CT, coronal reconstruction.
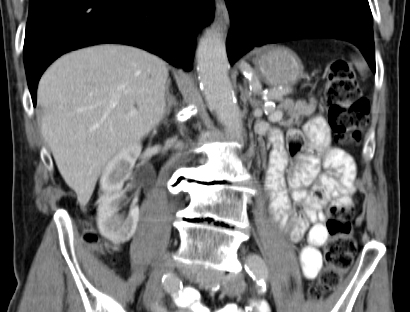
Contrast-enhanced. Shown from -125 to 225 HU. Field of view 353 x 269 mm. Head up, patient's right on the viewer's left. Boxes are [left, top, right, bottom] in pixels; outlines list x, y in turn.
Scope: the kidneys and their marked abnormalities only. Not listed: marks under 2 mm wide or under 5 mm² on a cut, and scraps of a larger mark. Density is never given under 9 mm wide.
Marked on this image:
Right kidney tissue: [95, 139, 143, 244]. No left kidney on this image.
| Finding and side | Description | Size on this cut | Attenuation | Position |
|---|---|---|---|---|
| abnormality, right kidney | only its edge is cut here | - | - | [99, 190, 107, 195] |